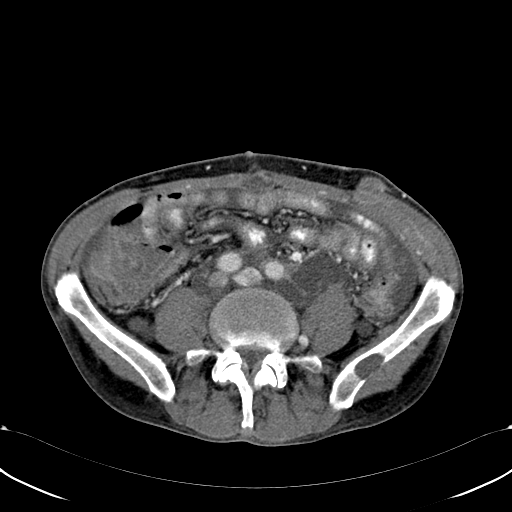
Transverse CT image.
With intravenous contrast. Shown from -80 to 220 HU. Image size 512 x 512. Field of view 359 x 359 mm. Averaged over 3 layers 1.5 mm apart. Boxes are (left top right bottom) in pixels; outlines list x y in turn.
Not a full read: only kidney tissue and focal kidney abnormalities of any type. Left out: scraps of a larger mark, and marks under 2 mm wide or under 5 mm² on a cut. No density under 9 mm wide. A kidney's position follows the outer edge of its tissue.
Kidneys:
No kidney is on this slice, which lies less than 3 cm below the level of the kidney.